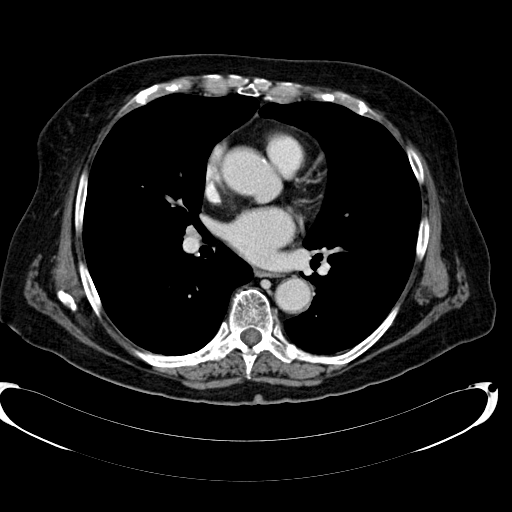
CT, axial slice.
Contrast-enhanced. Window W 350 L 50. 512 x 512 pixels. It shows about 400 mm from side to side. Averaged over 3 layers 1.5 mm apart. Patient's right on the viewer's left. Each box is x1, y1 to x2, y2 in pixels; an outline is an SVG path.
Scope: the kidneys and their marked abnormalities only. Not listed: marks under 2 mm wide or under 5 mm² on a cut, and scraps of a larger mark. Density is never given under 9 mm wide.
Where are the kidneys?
No kidney is on this slice, which lies about 13 cm above the level of the kidneys.
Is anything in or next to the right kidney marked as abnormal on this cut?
No.
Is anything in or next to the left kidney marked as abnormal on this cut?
No.